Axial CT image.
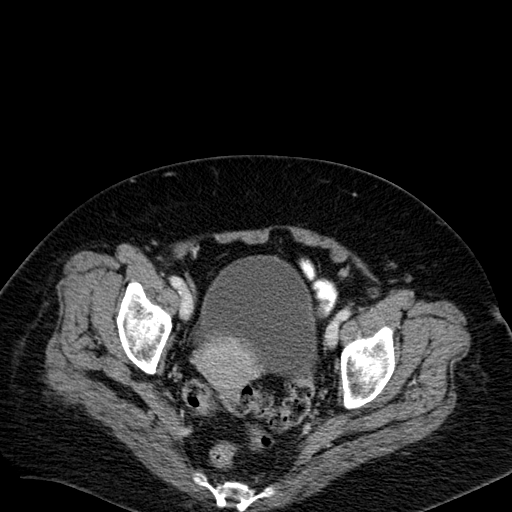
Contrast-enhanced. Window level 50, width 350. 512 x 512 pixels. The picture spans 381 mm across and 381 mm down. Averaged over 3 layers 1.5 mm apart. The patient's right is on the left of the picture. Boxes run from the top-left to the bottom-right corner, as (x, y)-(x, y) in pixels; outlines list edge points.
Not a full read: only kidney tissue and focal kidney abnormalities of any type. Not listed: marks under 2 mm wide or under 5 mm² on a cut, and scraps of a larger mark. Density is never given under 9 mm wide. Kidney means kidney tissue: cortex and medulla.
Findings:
No kidney is on this slice, which lies about 12 cm below the level of the kidneys.